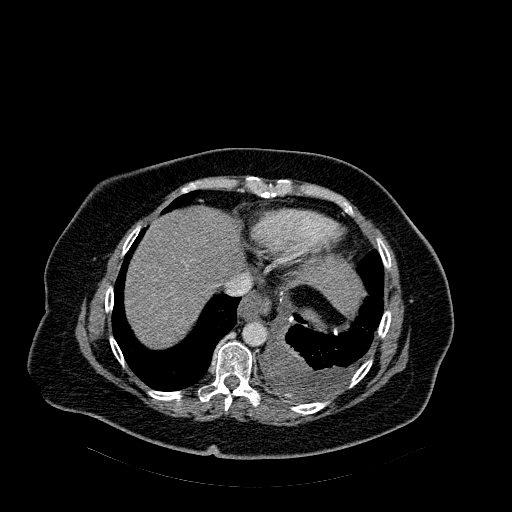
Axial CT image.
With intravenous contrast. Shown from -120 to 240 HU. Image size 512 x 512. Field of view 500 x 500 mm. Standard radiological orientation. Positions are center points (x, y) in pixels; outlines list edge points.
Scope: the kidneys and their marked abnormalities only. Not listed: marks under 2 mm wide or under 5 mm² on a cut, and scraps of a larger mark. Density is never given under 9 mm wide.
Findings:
The slice lies above the level of the kidneys, by roughly 7 cm; no kidney tissue is cut.